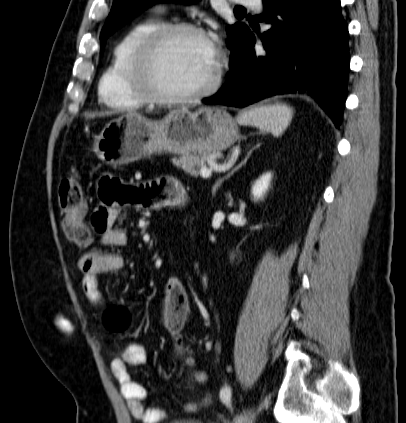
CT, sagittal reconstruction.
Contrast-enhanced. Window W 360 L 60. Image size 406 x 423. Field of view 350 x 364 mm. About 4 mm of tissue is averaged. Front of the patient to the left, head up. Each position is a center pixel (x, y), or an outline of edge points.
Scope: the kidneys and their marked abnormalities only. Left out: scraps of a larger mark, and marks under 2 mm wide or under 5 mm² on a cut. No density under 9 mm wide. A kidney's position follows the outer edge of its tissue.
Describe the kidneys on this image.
Left kidney tissue: outline (266, 172) (272, 173) (271, 187) (262, 200) (254, 200) (252, 196) (253, 183) (262, 174).
No focal abnormality is recorded in the left kidney on this cut.